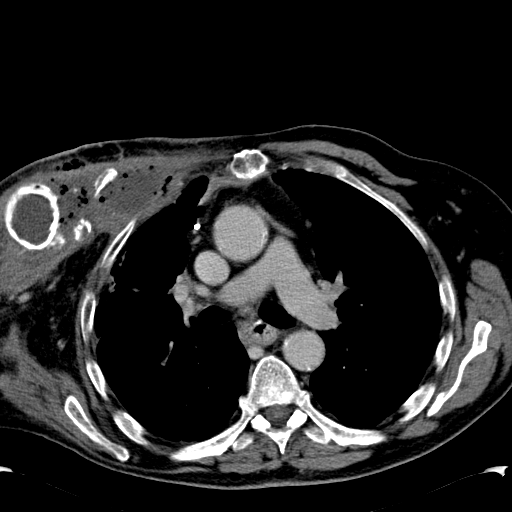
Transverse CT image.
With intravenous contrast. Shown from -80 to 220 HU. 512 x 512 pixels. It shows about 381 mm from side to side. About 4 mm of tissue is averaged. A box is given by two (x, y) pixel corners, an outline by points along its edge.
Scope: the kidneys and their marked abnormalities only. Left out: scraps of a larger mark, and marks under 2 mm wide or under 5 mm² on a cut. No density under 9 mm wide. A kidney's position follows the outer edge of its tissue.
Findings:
This slice is about 16 cm above the level of the kidneys and shows no kidney.